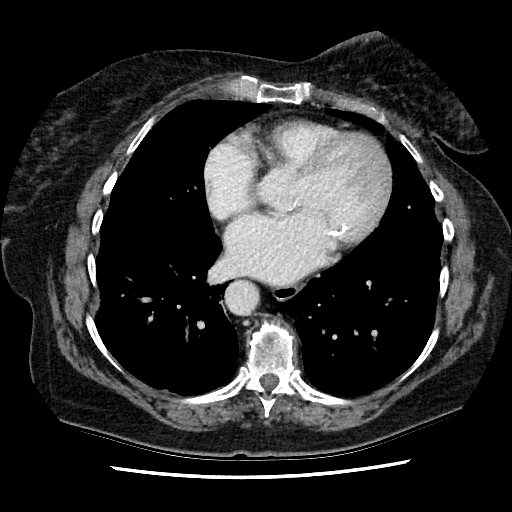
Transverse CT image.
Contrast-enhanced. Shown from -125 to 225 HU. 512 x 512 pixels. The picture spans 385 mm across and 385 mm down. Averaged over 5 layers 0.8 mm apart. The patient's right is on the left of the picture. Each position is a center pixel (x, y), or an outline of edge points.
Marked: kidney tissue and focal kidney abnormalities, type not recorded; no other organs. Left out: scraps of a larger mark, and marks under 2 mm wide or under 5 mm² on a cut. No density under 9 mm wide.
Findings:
No kidney is on this slice, which lies roughly 4 cm above the level of the kidneys.